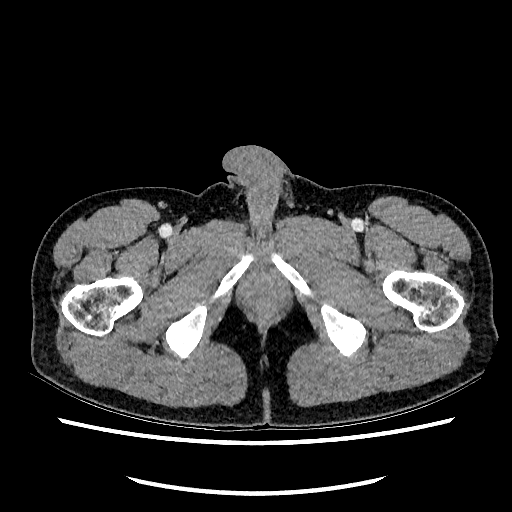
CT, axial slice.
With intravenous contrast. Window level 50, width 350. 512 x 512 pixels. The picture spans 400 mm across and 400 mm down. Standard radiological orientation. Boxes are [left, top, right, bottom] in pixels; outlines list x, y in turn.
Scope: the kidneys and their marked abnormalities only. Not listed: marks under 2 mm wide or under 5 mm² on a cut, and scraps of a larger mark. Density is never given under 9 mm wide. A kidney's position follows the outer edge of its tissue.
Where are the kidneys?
The slice lies below the level of the kidneys, by about 22 cm; no kidney tissue is cut.
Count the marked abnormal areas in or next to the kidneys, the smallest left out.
None.